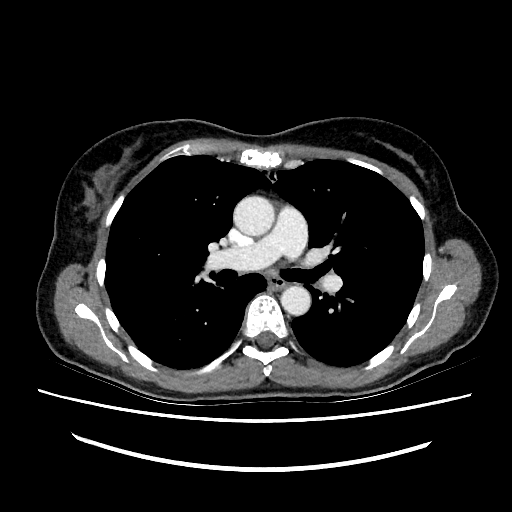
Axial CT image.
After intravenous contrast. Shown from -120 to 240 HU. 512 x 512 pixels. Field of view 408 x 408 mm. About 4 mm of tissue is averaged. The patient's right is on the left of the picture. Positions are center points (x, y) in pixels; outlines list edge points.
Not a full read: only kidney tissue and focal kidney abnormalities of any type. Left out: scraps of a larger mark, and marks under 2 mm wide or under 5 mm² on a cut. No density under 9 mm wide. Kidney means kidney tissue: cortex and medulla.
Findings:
The slice lies above the level of the kidneys, by about 15 cm; no kidney tissue is cut.